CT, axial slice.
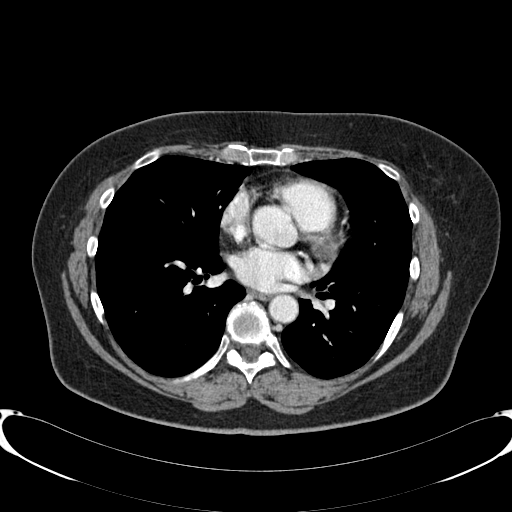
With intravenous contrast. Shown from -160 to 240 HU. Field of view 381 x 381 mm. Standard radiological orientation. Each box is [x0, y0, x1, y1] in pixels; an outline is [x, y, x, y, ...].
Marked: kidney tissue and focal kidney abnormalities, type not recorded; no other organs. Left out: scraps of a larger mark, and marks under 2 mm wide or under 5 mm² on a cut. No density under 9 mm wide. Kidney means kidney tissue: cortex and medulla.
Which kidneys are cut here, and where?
The slice lies above the level of the kidneys, by about 13 cm; no kidney tissue is cut.
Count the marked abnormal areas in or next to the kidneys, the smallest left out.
None.